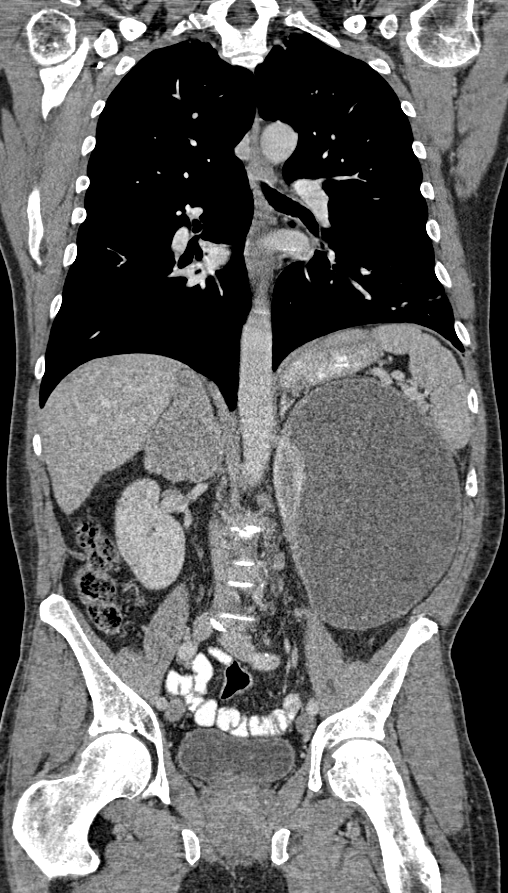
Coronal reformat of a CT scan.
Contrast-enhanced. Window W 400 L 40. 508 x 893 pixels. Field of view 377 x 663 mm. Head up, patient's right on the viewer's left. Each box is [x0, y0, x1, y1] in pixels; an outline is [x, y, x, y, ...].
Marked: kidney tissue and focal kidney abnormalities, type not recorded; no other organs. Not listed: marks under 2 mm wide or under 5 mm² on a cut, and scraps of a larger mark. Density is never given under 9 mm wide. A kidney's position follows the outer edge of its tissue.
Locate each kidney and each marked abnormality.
Right kidney [114, 478, 186, 591]. Left kidney tissue: outline [283, 432, 291, 438, 298, 451, 305, 472, 296, 517, 296, 525, 299, 538, 298, 554, 303, 573, 305, 575, 305, 578, 302, 579, 300, 578, 295, 568, 289, 551, 286, 525, 284, 518, 280, 513, 280, 508, 274, 490, 274, 457, 280, 445].
| Finding | Site and notes | Size | Density | Location |
|---|---|---|---|---|
| focal lesion, left kidney | - | 187 x 137 mm | mean about 15 HU, lower than the kidney tissue beside it (about 80 HU) | outline [361, 377, 373, 378, 397, 391, 412, 401, 424, 412, 451, 457, 458, 476, 462, 502, 459, 535, 454, 555, 446, 570, 432, 589, 421, 598, 419, 602, 414, 606, 401, 613, 394, 619, 382, 623, 376, 627, 365, 629, 350, 629, 338, 628, 323, 619, 311, 606, 308, 593, 302, 580, 305, 577, 305, 576, 302, 572, 301, 563, 298, 556, 299, 540, 296, 526, 296, 516, 305, 474, 299, 455, 293, 443, 285, 433, 285, 428, 291, 419, 292, 412, 301, 401, 312, 391, 318, 387, 324, 386, 334, 381] |
The right kidney shows no marked focal lesion here.